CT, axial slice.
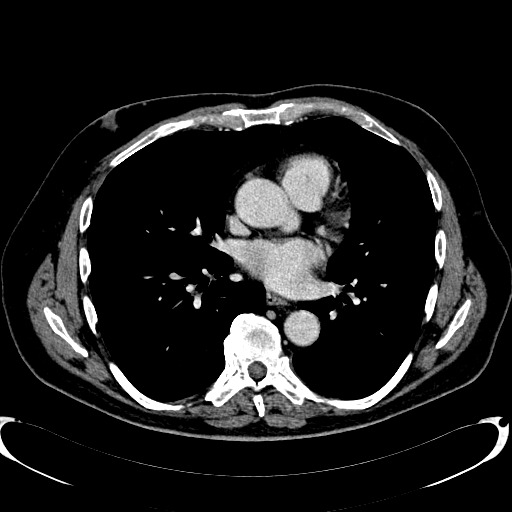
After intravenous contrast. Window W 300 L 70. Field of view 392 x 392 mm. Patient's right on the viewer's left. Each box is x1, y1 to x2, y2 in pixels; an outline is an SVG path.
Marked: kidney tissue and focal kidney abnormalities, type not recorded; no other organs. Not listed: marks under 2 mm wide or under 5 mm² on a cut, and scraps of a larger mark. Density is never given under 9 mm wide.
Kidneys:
No kidney is on this slice, which lies roughly 12 cm above the level of the kidneys.